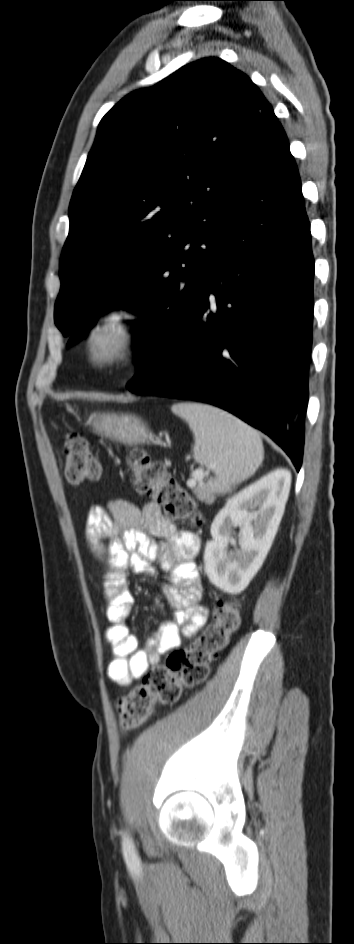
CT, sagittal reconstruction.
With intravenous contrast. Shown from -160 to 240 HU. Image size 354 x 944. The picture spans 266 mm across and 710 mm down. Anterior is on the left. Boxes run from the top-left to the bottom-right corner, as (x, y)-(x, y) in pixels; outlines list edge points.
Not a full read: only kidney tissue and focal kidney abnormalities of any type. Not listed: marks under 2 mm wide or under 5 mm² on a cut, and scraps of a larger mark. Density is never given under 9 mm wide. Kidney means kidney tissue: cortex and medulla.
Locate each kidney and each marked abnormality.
The left renal parenchyma is at (202, 466)-(294, 598).
The left kidney shows no marked abnormality here.